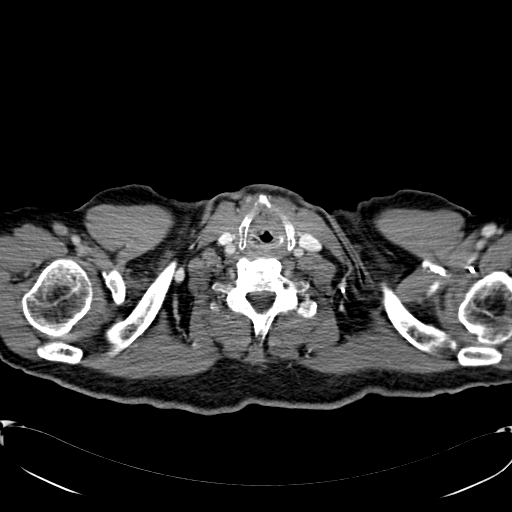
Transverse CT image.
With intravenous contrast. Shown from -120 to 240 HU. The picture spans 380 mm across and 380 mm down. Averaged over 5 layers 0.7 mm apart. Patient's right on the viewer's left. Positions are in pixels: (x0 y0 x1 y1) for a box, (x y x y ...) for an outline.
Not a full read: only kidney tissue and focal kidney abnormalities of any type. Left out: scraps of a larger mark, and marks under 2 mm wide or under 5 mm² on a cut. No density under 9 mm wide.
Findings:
No kidney is on this slice, which lies roughly 29 cm above the level of the kidney.